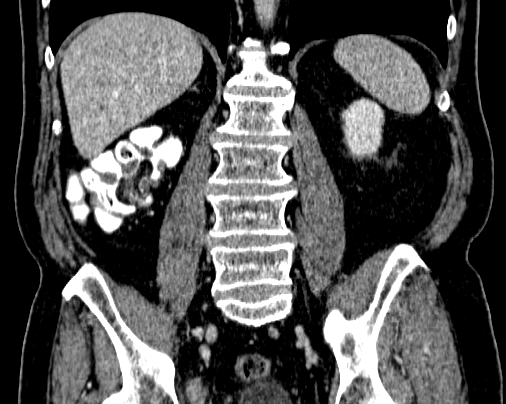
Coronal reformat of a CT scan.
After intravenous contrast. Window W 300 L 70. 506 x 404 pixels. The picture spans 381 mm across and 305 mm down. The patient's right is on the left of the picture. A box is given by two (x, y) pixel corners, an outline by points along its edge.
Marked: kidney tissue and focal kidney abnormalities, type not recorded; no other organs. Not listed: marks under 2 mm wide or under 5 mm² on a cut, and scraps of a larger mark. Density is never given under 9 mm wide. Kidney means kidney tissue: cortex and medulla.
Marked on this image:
No right kidney on this image. Left kidney tissue: outline (363, 97) (377, 102) (383, 110) (385, 118) (383, 128) (383, 141) (381, 143) (379, 151) (376, 154) (376, 157) (373, 157) (371, 159) (366, 157) (364, 159) (356, 159) (352, 157) (344, 141) (342, 116) (343, 112) (348, 108) (348, 106) (352, 102).
The left kidney shows no marked lesion here.